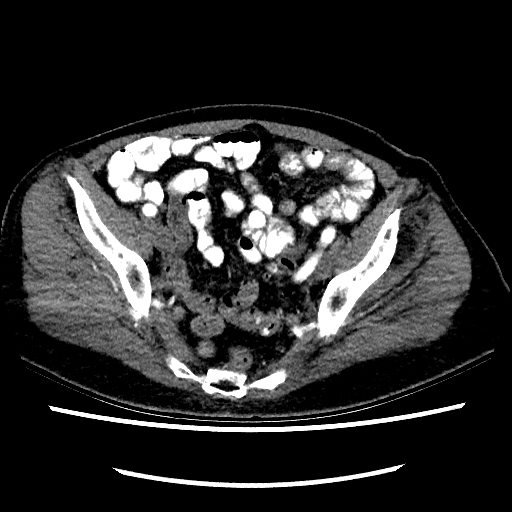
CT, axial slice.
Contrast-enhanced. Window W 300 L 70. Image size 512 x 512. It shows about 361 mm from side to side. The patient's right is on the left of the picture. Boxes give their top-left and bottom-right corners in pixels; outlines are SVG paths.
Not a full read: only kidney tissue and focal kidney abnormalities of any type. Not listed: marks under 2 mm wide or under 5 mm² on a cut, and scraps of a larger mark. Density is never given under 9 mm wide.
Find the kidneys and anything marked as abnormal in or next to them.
This slice is about 8 cm below the level of the kidneys and shows no kidney.